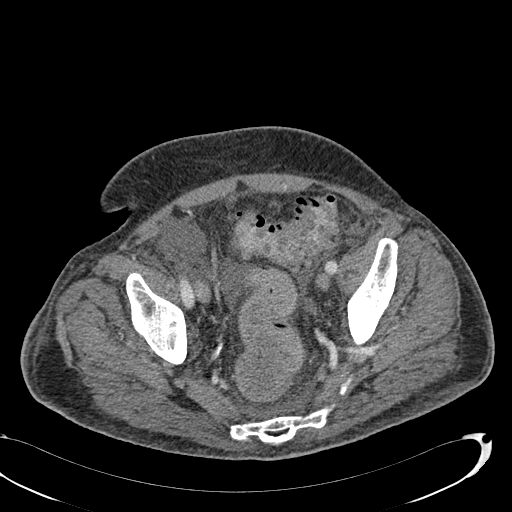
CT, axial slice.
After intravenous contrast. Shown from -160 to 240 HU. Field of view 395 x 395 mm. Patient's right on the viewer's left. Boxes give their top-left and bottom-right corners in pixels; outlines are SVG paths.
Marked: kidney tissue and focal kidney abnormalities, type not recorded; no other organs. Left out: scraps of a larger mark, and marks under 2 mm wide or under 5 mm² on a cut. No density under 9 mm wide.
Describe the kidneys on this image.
The slice lies below the level of the kidneys, by about 8 cm; no kidney tissue is cut.